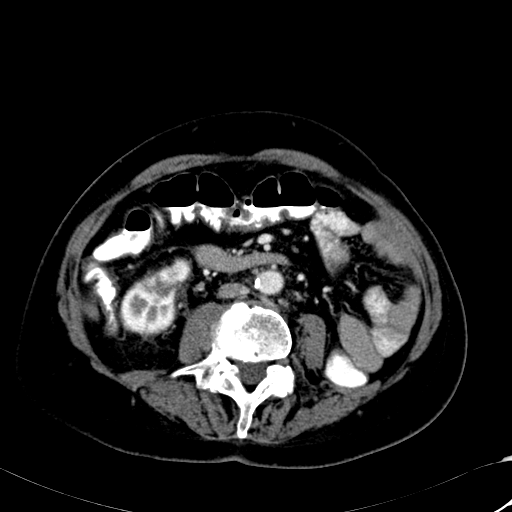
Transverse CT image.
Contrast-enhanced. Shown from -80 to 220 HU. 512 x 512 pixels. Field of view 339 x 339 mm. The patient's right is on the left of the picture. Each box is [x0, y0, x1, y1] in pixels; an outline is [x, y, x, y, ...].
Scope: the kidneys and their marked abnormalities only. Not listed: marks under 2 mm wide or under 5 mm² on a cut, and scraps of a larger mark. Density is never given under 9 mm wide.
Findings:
Right kidney tissue: [120, 256, 192, 336], cut through its lower pole. The left kidney is not seen on this cut.
The right kidney shows no marked focal abnormality here.